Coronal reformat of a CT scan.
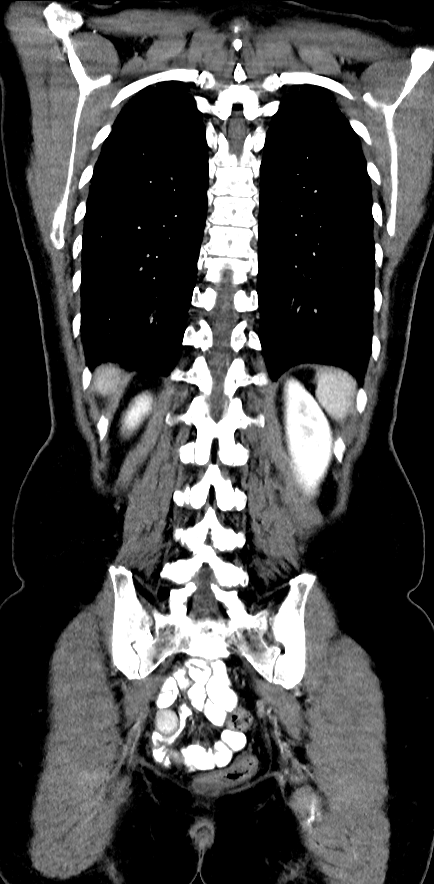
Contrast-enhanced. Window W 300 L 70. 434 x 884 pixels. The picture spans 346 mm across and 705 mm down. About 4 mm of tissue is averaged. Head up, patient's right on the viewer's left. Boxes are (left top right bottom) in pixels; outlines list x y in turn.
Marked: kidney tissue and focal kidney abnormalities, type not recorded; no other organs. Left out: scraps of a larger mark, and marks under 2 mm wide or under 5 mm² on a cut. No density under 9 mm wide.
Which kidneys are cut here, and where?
The right renal parenchyma is at (121 392 155 430). The left renal parenchyma is at (282 378 332 495).
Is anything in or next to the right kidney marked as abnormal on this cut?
No. The right kidney shows no marked abnormality here.
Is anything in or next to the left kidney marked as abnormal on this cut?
No. No abnormality is recorded in the left kidney on this cut.